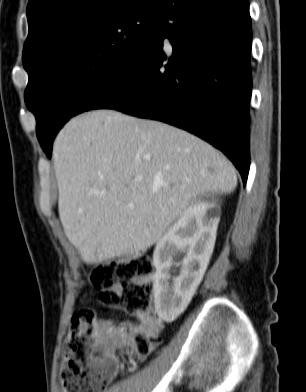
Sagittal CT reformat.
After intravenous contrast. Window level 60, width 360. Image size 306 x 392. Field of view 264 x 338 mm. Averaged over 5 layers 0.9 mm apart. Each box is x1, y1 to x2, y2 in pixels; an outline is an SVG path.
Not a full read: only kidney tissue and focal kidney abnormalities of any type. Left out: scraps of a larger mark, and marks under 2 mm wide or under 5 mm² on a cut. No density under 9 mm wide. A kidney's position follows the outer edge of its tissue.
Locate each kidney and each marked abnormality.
Right kidney tissue: outline M207 200L210 202H214L216 205L208 210L205 218L206 220L208 221L216 217L219 218L217 237L214 243L212 257L209 262L208 268L204 274L202 282L198 286L195 296L192 298L188 306L179 317L172 322H166L158 317L154 312L152 298V274L155 269L153 266L154 249L160 237L170 228L186 209L192 205Z.
Abnormality of the right kidney, at x1=204 y1=205 x2=221 y2=222; only its edge is cut here. The right kidney has an abnormality of 10 x 5 mm, at x1=211 y1=192 x2=221 y2=205.